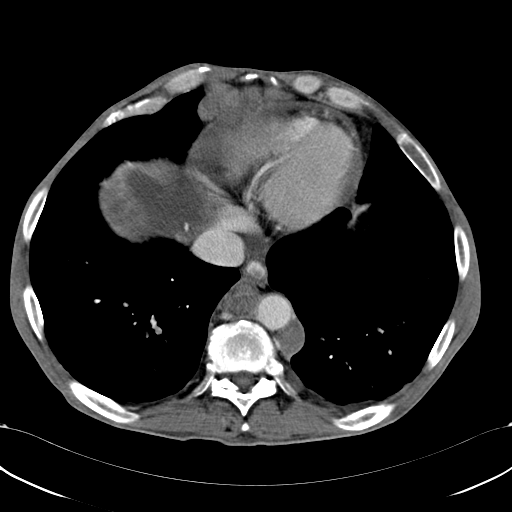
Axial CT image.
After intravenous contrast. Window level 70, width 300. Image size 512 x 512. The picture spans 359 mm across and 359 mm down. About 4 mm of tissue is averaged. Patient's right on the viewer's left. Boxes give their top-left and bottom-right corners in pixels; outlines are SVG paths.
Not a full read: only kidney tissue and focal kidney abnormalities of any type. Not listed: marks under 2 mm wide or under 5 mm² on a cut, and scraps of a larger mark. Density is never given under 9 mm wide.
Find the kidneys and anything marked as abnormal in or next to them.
No kidney is on this slice, which lies roughly 10 cm above the level of the kidney.